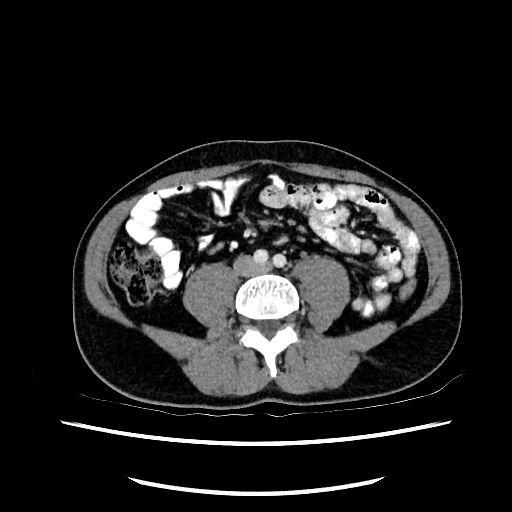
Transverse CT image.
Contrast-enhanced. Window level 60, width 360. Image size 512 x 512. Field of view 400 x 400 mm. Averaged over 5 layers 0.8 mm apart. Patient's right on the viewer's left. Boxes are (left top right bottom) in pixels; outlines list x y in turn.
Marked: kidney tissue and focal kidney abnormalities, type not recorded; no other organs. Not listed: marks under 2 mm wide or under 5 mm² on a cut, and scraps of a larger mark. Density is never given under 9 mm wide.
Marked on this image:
The slice lies below the level of the kidneys, by roughly 3 cm; no kidney tissue is cut.